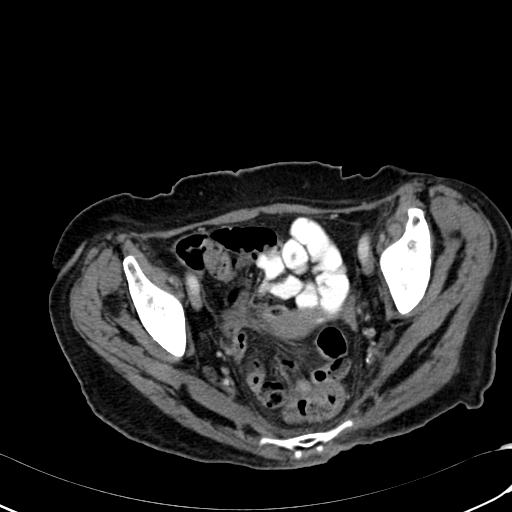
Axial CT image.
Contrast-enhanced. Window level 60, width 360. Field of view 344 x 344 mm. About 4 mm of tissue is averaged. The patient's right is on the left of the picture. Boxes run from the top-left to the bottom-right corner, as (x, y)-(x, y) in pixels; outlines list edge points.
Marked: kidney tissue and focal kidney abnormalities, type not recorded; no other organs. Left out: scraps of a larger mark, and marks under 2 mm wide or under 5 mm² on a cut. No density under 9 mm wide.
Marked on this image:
The slice lies below the level of the kidneys, by roughly 12 cm; no kidney tissue is cut.